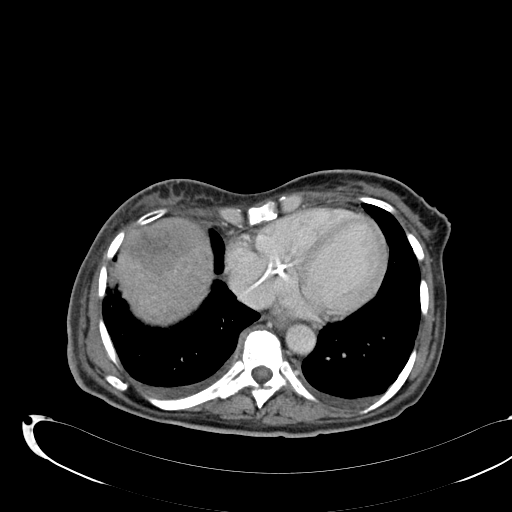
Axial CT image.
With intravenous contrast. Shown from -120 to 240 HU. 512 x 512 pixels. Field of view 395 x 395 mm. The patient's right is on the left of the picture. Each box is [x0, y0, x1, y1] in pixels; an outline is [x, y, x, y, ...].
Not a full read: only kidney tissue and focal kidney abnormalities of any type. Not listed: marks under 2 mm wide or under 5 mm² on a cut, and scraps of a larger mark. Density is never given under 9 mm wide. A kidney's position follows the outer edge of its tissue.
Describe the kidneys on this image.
No kidney is on this slice, which lies roughly 6 cm above the level of the kidneys.